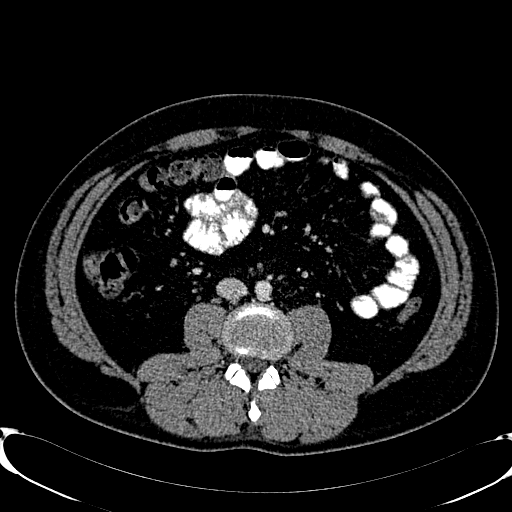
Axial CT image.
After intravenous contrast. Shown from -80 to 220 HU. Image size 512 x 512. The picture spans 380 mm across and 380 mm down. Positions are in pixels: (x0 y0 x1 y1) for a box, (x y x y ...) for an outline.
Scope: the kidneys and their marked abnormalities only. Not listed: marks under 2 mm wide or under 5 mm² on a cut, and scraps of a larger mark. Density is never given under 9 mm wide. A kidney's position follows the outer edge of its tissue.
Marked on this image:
The slice lies below the level of the kidneys, by less than 3 cm; no kidney tissue is cut.